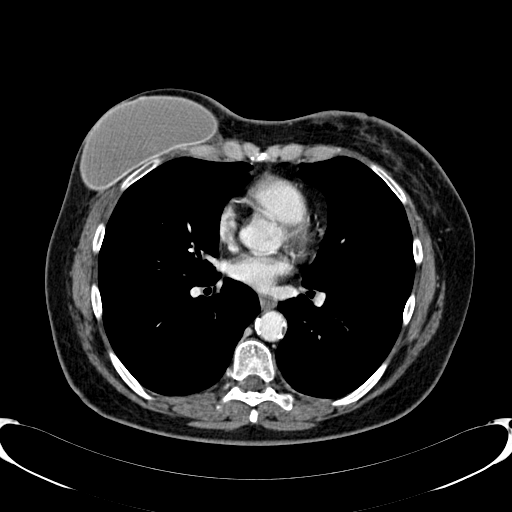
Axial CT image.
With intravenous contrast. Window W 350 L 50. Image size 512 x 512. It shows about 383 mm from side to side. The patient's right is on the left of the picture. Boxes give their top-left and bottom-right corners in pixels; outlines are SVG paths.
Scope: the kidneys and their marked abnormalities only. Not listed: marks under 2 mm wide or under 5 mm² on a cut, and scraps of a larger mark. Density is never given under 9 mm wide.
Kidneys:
The slice lies above the level of the kidneys, by roughly 12 cm; no kidney tissue is cut.